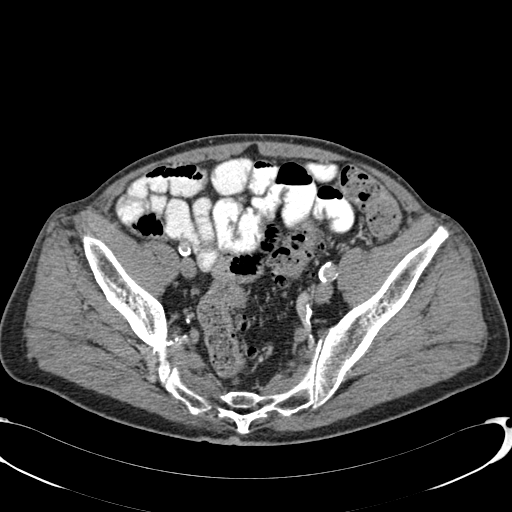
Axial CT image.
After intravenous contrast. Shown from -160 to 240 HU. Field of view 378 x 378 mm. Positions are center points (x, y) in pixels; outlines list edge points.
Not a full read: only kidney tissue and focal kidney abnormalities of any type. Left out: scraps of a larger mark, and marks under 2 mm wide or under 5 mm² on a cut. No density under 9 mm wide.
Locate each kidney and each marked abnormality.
The slice lies below the level of the kidneys, by about 8 cm; no kidney tissue is cut.